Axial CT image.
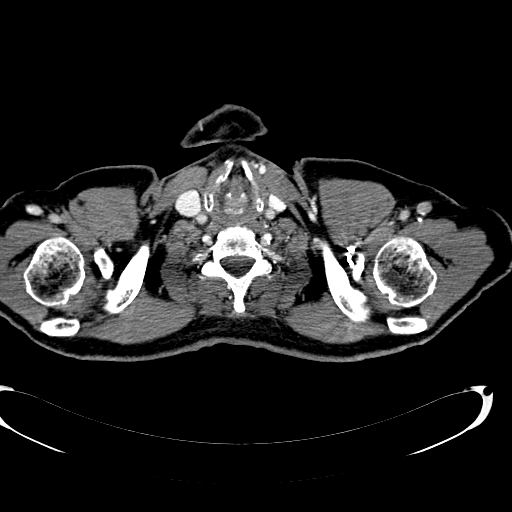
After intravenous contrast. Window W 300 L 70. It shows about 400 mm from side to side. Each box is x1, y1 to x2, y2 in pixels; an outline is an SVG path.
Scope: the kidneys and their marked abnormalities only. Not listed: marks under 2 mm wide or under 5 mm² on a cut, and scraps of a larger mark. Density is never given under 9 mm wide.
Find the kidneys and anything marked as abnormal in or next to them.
No kidney is on this slice, which lies about 32 cm above the level of the kidney.